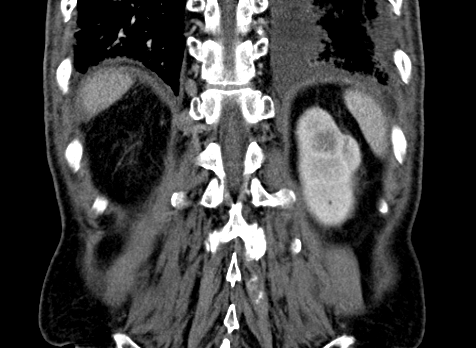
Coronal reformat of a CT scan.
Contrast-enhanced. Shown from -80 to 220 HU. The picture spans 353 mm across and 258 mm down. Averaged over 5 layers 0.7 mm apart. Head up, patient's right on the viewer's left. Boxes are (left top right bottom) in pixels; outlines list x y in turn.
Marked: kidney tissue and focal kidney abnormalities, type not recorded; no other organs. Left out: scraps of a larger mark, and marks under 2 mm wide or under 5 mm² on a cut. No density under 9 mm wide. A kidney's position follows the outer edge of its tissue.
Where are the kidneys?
The right kidney is not seen on this cut. Left kidney tissue: (292 105 363 228).
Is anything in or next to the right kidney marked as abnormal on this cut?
None to list on this cut.
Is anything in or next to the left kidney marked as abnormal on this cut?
Yes. Left renal focal abnormality, at (327 200 333 205); smaller than 5 mm in this plane.